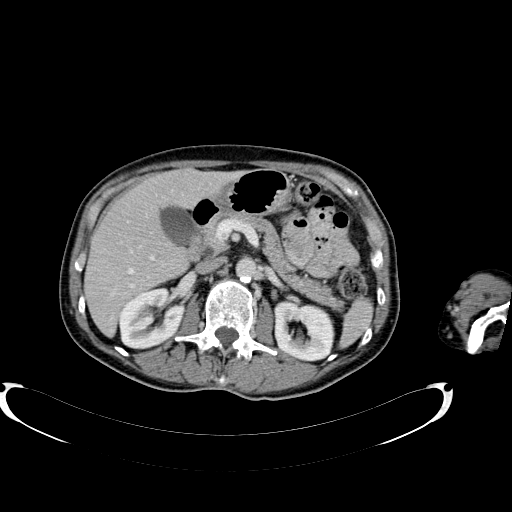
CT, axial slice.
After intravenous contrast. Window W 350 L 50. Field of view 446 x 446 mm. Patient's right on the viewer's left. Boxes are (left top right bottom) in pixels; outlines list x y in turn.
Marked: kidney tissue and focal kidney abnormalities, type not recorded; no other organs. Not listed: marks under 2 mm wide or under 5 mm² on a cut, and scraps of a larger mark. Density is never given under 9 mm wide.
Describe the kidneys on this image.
Right kidney tissue: outline (156 289 167 290 168 297 160 308 157 306 154 306 152 308 152 311 155 313 155 318 151 325 154 328 157 328 162 321 165 313 175 306 183 305 184 311 181 323 176 332 171 337 166 339 163 343 159 345 153 345 148 348 131 348 123 342 121 336 121 329 119 323 121 312 126 304 140 293), at the level of its interpolar region. Left kidney tissue: outline (283 301 295 304 296 307 299 309 303 306 314 305 320 307 328 313 333 326 334 341 330 353 324 359 319 361 301 361 289 355 278 346 275 337 275 308 279 303).
No focal abnormality is recorded in the left kidney on this cut.